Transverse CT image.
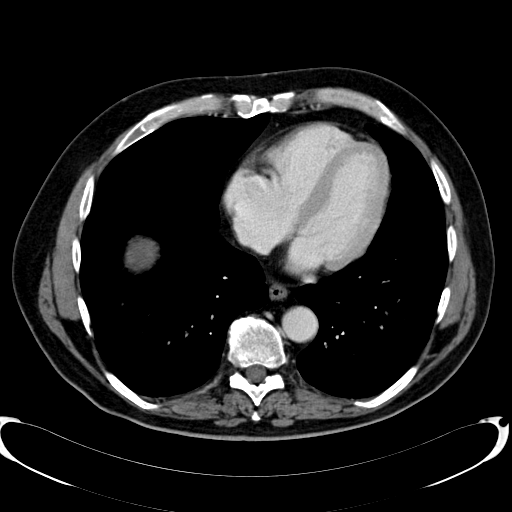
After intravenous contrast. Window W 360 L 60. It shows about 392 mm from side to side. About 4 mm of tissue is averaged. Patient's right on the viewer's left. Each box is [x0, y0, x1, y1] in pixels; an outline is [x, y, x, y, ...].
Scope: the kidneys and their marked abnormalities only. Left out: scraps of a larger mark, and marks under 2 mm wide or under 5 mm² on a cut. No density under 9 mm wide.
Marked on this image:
The slice lies above the level of the kidneys, by roughly 8 cm; no kidney tissue is cut.